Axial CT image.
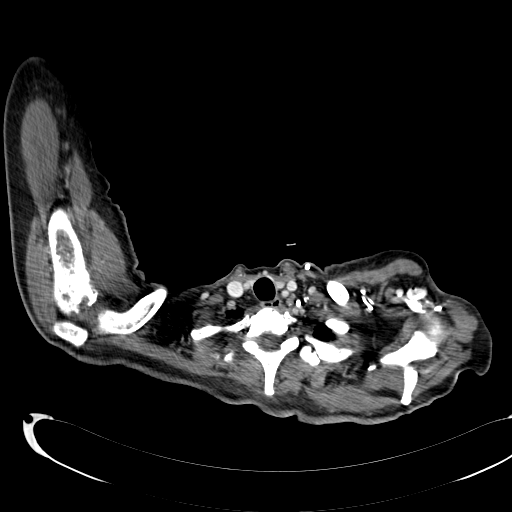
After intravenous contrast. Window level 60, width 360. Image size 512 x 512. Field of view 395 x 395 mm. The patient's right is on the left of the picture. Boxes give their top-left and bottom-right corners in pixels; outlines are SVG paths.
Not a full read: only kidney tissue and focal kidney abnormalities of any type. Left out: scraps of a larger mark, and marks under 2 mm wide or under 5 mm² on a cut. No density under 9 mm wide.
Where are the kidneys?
This slice is roughly 22 cm above the level of the kidneys and shows no kidney.
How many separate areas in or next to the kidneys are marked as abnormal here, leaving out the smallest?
None.